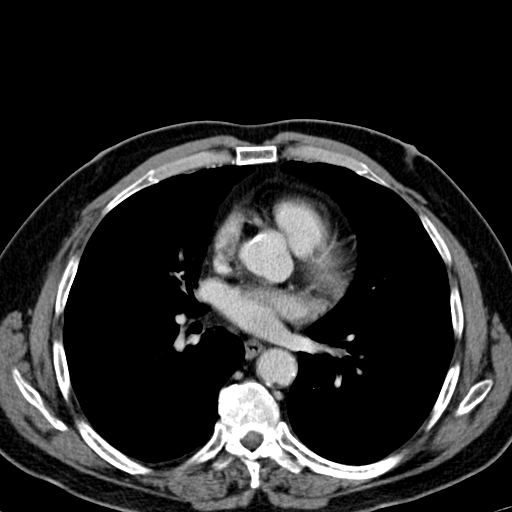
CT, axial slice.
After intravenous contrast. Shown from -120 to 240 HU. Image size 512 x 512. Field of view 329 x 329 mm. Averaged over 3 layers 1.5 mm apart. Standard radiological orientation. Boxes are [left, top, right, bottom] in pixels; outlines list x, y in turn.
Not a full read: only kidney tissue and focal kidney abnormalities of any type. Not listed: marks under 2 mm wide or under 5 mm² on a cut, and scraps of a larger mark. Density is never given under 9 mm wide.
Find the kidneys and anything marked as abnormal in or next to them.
No kidney is on this slice, which lies about 10 cm above the level of the kidneys.